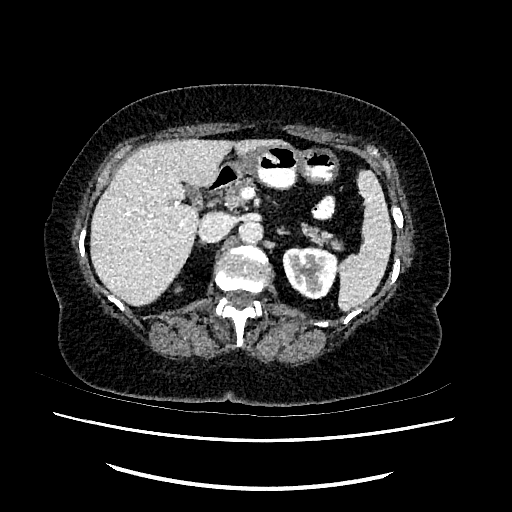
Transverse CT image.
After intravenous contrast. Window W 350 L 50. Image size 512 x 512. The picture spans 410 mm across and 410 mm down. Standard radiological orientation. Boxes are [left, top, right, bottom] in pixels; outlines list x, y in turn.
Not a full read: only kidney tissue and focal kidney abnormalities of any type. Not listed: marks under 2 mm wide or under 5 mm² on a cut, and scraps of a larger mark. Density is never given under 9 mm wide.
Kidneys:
The right renal parenchyma is at [172, 284, 185, 296]. Left kidney tissue: outline [290, 249, 323, 250, 332, 254, 336, 258, 337, 270, 335, 279, 331, 288, 324, 296, 317, 298, 308, 298, 297, 292, 292, 287, 286, 277, 283, 263, 284, 254]; the slice crosses its upper pole.
No focal abnormality is marked in either kidney on this image.